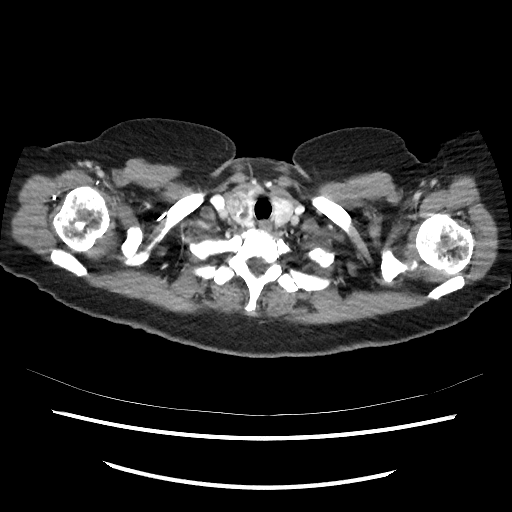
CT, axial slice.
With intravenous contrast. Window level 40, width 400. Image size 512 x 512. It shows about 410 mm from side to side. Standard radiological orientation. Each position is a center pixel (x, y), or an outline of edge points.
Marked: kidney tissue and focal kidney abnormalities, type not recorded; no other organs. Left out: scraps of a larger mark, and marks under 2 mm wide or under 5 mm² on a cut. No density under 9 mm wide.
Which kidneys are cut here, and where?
No kidney is on this slice, which lies about 25 cm above the level of the kidneys.
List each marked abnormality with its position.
None.